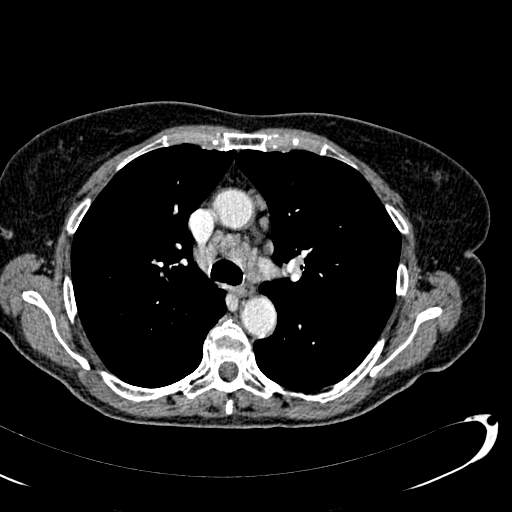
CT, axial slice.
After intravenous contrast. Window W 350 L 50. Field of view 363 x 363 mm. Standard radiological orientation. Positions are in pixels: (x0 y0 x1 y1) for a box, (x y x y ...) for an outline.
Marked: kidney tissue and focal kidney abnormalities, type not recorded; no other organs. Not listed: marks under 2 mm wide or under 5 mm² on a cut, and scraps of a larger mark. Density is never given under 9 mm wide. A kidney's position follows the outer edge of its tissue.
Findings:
The slice lies above the level of the kidneys, by about 17 cm; no kidney tissue is cut.